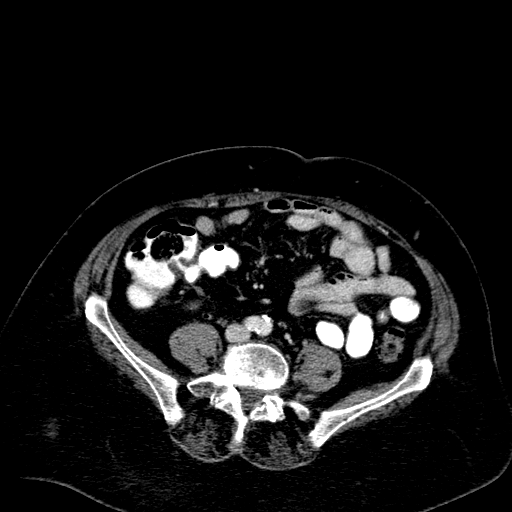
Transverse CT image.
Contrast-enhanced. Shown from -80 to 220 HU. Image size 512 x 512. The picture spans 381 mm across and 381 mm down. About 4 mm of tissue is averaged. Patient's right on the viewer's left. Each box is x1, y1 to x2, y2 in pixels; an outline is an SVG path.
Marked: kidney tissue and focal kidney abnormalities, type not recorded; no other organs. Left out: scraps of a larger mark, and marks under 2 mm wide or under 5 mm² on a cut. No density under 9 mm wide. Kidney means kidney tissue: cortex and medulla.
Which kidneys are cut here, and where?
No kidney is on this slice, which lies about 3 cm below the level of the kidneys.
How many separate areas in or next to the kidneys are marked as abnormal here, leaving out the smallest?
None.